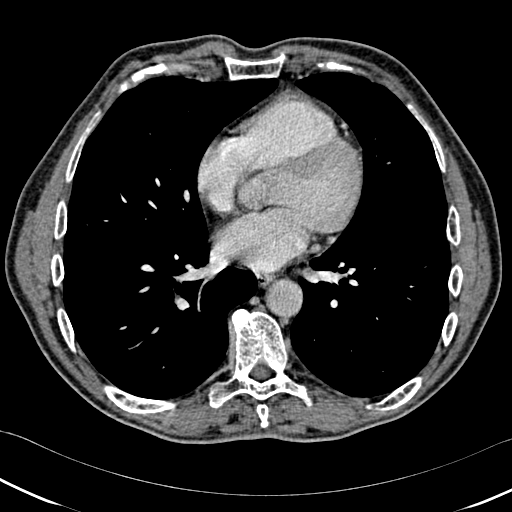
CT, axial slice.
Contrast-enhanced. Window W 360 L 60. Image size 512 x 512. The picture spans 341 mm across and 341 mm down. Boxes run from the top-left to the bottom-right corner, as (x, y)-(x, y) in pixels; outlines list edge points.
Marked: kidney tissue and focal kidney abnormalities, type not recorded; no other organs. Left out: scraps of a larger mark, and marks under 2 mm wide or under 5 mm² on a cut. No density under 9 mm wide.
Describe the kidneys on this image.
The slice lies above the level of the kidneys, by roughly 9 cm; no kidney tissue is cut.